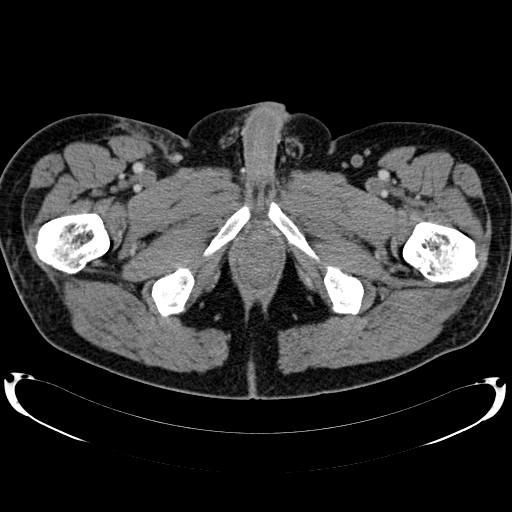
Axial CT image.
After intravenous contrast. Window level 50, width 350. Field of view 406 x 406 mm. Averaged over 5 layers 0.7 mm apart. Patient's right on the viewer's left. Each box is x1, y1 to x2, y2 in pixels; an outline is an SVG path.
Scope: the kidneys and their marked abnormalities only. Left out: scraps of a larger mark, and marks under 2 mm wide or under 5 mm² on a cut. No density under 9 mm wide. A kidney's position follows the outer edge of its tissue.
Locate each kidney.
No kidney is on this slice, which lies about 23 cm below the level of the kidneys.
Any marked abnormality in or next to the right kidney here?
No.
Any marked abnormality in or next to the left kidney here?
No.